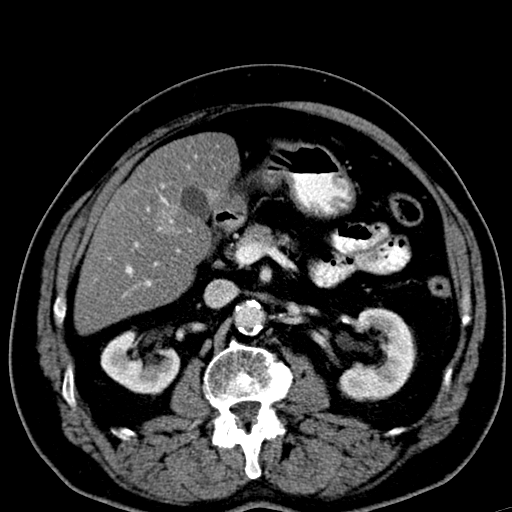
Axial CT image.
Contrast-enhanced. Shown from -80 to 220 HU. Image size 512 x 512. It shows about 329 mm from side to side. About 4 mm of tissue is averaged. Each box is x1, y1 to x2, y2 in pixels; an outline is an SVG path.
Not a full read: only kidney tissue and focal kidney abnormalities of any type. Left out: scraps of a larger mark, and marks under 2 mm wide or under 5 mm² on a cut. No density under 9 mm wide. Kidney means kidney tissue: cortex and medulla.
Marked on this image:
Right kidney tissue: x1=99 y1=331 x2=182 y2=395. The left renal parenchyma is at x1=337 y1=306 x2=415 y2=401.
The right kidney shows no marked lesion here.